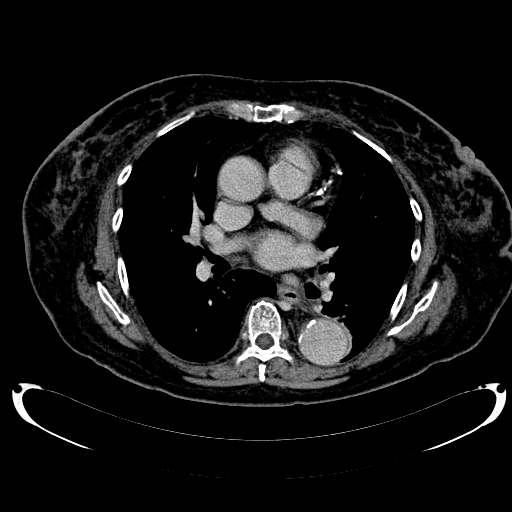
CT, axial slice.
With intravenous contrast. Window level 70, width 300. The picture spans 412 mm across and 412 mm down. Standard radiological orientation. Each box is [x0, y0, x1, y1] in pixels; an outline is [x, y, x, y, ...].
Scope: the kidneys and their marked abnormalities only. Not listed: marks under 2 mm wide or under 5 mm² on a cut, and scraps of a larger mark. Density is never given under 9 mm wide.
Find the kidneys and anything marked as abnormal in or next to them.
This slice is roughly 13 cm above the level of the kidneys and shows no kidney.